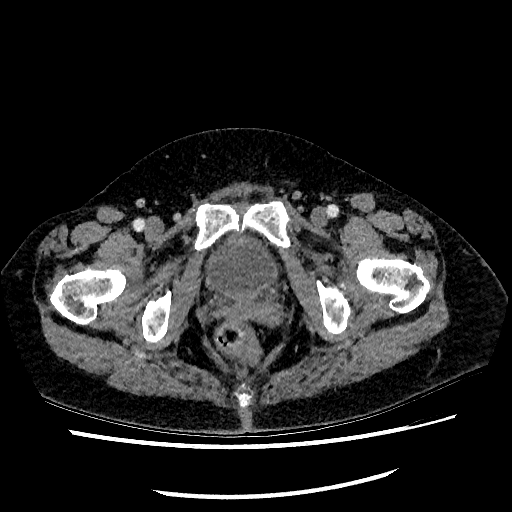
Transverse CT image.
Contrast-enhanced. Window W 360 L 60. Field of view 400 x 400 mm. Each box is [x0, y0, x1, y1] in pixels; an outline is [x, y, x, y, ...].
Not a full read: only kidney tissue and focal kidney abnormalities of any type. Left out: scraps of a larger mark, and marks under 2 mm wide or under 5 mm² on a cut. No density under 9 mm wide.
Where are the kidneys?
No kidney is on this slice, which lies roughly 16 cm below the level of the kidneys.
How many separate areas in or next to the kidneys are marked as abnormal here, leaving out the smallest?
None.